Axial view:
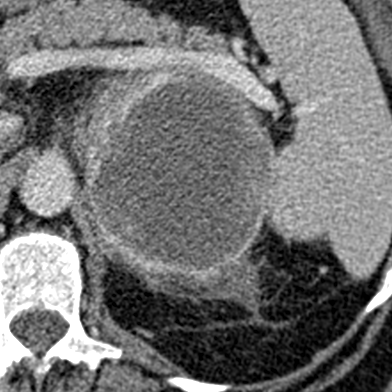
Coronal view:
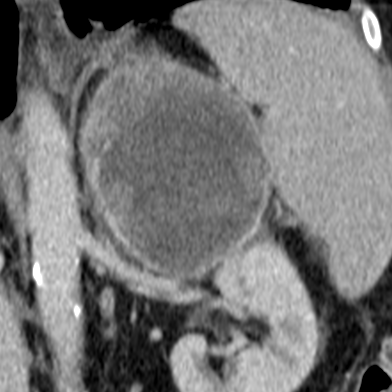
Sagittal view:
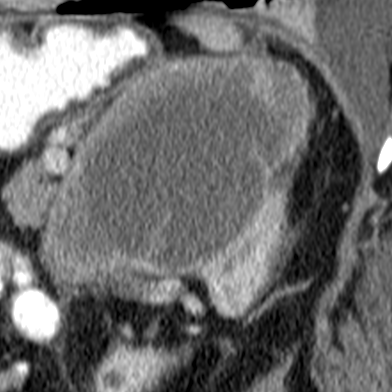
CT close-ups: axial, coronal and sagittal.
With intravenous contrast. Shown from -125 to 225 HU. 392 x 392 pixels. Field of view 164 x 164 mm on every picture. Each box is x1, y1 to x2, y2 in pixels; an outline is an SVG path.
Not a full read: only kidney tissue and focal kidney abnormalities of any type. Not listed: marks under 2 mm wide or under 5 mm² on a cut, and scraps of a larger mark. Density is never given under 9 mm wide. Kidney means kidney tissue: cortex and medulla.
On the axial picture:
No left kidney tissue is outlined on this cut, only the mass.
Mass next to the left kidney, 87 mm, outline M154 69H179L192 72L203 79L210 81L232 95L241 103L250 117L252 123L261 137L266 153V168L264 170V191L259 198V212L250 228V237L248 241L233 254L221 259L203 270L191 273L189 275H151L142 271L108 236V234L104 230L95 212L94 203L90 195V189L88 187V146L91 139L90 131L92 129V122L97 112V108L101 104L103 97L115 85V83L131 76L140 74L142 72Z; more likely arising from the adrenal gland than from the kidney; average density 30 HU.
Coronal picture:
Left kidney tissue: outline M261 246H272L283 254L293 265L306 288L308 297L313 306L317 329L316 361L313 371L309 375L305 383L301 385L296 391H180L175 382L174 373L171 369L170 355L175 347L176 342L184 334H198L204 339L206 342V346L209 349L207 360L210 370L214 376L223 381H225L229 377L230 368L236 356L242 349L249 348L254 345H259L265 339L268 332L266 323L252 312L249 304L246 301L237 298L223 297L214 280L217 270L227 262L237 258L238 252L249 251Z.
99 mm mass next to the left kidney, outline M129 55L142 57H159L169 62L184 65L211 79L216 80L219 83H222L227 87H230L250 112L265 149V173L262 211L240 240L231 257L214 269L204 274V280H172L167 273H159L156 270L146 269L145 265L139 259L135 258L115 240L99 208L89 180L90 175L83 155L85 113L98 89L118 69L131 61L132 60L127 56Z; more likely arising from the adrenal gland than from the kidney.
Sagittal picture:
Left kidney tissue: in two parts, outline M119 342H123L134 349H163L166 352L172 353L177 356L178 361L173 365L172 369H169L159 379L158 383L150 391H96V372L100 368L104 358Z and outline M277 190L285 191V223L281 235V240L276 251L274 261L271 265L269 278L260 296L248 311L233 319H229L218 312L214 306L209 296L206 283L202 278V269L204 266L213 262L227 248L238 241L246 228L254 221L257 213L261 209L263 204L269 200L273 192Z.
Mass next to the left kidney, 134 mm, outline M241 53L249 55H259L263 58H271L274 61L284 62L293 69L305 87L310 115L295 145L293 153L275 171L270 181L268 193L261 211L252 221L240 239L220 255L215 262H209L191 273L177 276L172 279L152 280L146 284H135L131 287L121 288L117 291H91L86 287L79 285L61 284L53 280L52 277L54 274L44 258L42 248L43 232L49 213L72 164L74 155L101 115L109 110L126 87L162 68L176 58L190 56H226Z; more likely arising from the adrenal gland than from the kidney. 10 mm abnormality of the left kidney, anterior part, at x1=100 y1=368 x2=129 y2=390.
Axial x1=86 y1=67 x2=268 y2=277, coronal x1=81 y1=53 x2=267 y2=282 and sagittal x1=40 y1=51 x2=312 y2=293 show the same mass: next to the left kidney, transverse 76 mm, AP 112 mm, craniocaudal 100 mm, more likely arising from the adrenal gland than from the kidney.